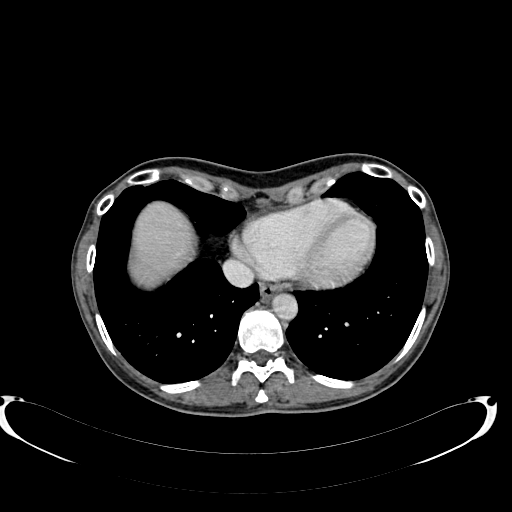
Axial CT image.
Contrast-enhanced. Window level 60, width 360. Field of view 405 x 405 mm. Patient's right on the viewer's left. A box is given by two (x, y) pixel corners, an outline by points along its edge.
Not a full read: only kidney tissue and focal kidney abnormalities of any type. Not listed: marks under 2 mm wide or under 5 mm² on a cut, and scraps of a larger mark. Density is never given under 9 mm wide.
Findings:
The slice lies above the level of the kidney, by roughly 5 cm; no kidney tissue is cut.